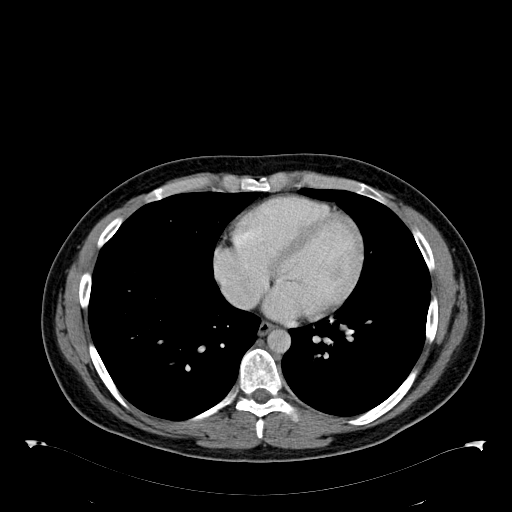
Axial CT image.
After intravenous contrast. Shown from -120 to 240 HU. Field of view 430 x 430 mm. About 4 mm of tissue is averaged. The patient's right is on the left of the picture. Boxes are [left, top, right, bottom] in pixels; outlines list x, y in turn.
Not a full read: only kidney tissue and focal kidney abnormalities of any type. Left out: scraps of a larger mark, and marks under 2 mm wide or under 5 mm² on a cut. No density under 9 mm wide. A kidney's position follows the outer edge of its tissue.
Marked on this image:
The slice lies above the level of the kidneys, by about 10 cm; no kidney tissue is cut.